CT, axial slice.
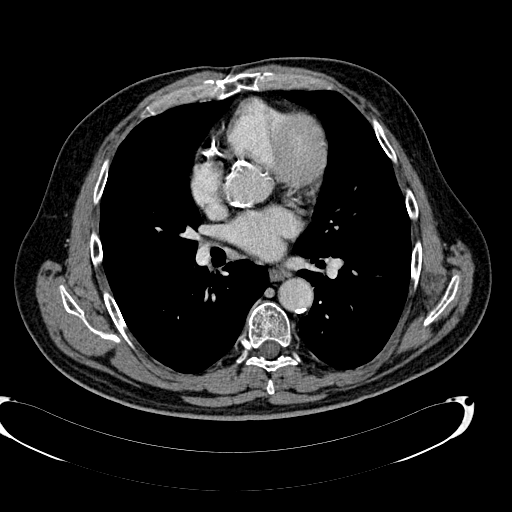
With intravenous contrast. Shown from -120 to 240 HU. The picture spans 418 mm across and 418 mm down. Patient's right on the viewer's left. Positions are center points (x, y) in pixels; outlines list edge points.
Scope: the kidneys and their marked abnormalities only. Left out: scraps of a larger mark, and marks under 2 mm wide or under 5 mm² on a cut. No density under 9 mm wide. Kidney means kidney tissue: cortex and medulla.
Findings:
No kidney is on this slice, which lies roughly 14 cm above the level of the kidneys.